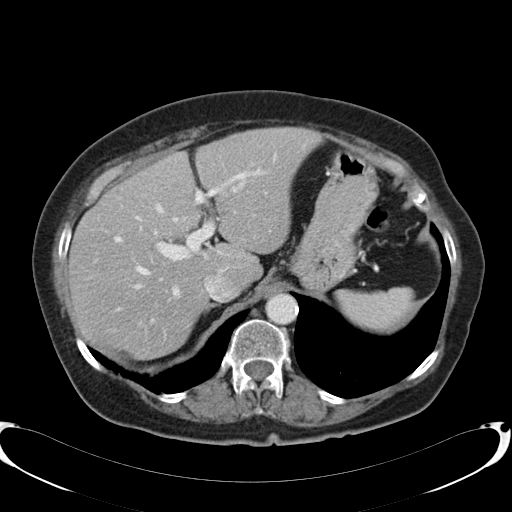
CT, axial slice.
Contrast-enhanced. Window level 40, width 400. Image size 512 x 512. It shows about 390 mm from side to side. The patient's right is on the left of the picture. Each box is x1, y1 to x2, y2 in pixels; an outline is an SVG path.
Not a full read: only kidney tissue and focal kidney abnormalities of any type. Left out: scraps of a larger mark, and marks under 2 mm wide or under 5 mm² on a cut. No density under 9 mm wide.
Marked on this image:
This slice is less than 3 cm above the level of the kidney and shows no kidney.